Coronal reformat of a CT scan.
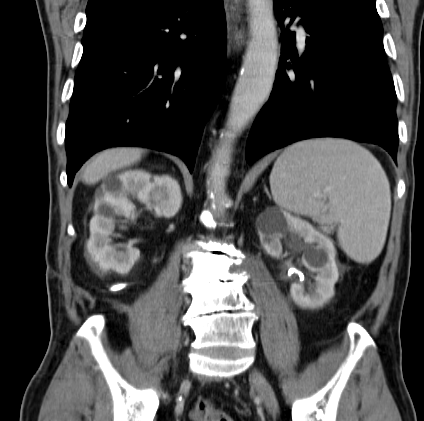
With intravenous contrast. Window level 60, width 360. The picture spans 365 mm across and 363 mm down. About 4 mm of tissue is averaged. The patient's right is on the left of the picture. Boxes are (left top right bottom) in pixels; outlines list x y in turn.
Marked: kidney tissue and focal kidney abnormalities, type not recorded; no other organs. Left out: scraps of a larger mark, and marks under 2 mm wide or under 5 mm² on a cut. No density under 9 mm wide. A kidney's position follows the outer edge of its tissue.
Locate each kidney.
Right kidney tissue: outline (138 168 143 168 154 175 170 175 180 186 183 197 182 204 180 209 174 215 169 217 162 217 156 214 153 207 146 208 143 206 139 202 137 194 131 193 129 197 130 204 133 211 131 214 126 215 118 220 111 240 115 243 124 243 131 239 138 240 133 245 133 246 138 249 140 257 136 264 126 275 121 275 118 273 103 274 99 269 95 267 95 264 93 262 94 256 89 251 87 240 89 235 90 220 93 215 94 197 98 197 99 199 97 213 104 218 113 217 116 213 111 205 108 202 104 202 102 200 105 194 98 190 98 187 103 184 105 186 105 189 109 193 119 193 124 186 118 177 119 174 128 170). Left kidney tissue: outline (282 209 306 220 325 237 333 239 337 244 337 264 340 268 340 272 337 280 336 292 333 299 329 303 324 304 324 308 315 312 306 312 296 306 291 299 290 287 293 283 301 283 302 290 304 292 308 294 314 292 316 290 315 273 307 270 302 257 305 256 309 266 314 268 321 268 326 265 328 260 328 255 321 249 315 249 308 246 298 235 294 233 291 235 287 235 281 241 283 242 284 251 280 258 274 259 261 250 258 232 262 234 263 240 267 243 269 243 275 237 275 234 283 230 287 230 289 228).
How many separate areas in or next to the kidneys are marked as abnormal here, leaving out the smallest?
Seven.
- Abnormality of the right kidney, lateral part, 34 x 9 mm, at (83 241 105 279).
- Abnormality of the right kidney, lateral part, 27 x 15 mm, outline (96 190 101 190 105 193 105 196 101 199 105 202 109 202 111 204 111 206 116 212 114 217 103 218 97 214 97 208 98 208 97 207 99 203 98 202 99 200 96 197 94 197 94 192); mean about 20 HU, lower than the kidney tissue beside it (about 90 HU).
- Abnormality of the right kidney, 20 x 17 mm, at (102 173 125 194); attenuation near 10 HU, close to water in density.
- 6 x 5 mm abnormality of the right kidney, at (148 175 156 184).
- 34 x 29 mm abnormality of the left kidney, medial upper pole, at (255 204 290 244); mean about 5 HU, darker than the nearby kidney tissue (about 75 HU).
- Abnormality of the left kidney, 23 x 19 mm, at (303 246 329 269); attenuation near 5 HU, close to water in density.
- Abnormality of the left kidney, at point (326, 304); marked on only a few slices.